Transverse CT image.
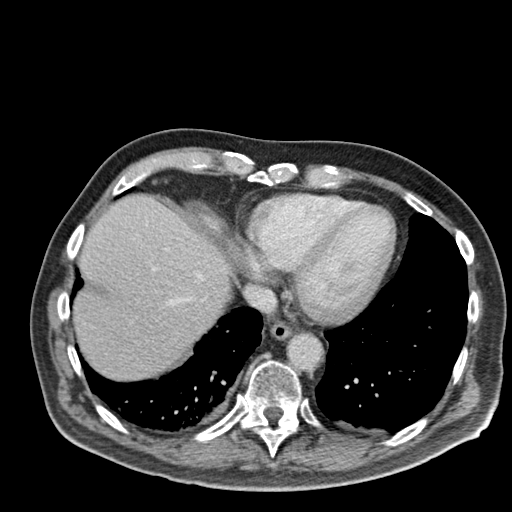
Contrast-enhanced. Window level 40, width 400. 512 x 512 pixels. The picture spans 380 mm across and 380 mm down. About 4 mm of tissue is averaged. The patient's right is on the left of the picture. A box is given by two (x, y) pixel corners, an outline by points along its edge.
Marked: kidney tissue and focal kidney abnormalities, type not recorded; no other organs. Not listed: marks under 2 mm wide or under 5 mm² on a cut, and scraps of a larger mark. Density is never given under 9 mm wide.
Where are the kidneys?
No kidney is on this slice, which lies roughly 7 cm above the level of the kidney.
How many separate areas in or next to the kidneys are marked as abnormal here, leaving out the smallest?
None.